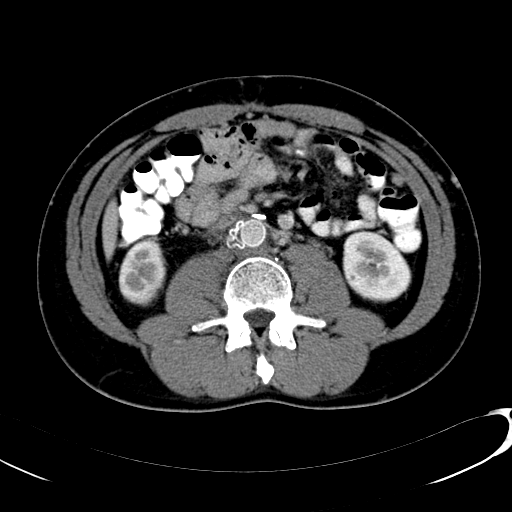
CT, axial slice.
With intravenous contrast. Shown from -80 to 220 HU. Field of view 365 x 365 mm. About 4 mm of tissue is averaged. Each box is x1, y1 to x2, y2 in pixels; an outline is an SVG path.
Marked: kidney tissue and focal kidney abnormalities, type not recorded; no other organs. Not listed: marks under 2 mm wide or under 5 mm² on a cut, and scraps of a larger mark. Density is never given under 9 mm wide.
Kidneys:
Right kidney tissue: outline M143 241H156L157 243H159L161 253L163 254L164 266L166 267V278L164 279L163 286L161 287L157 296L150 303L139 304L130 302L120 292L119 270L122 267L123 260L125 259L126 254L135 245L142 243Z; the slice crosses its lower pole. Left kidney tissue: outline M359 231H370L371 233H377L380 236L386 238L396 247V249L400 252L401 256L407 262L411 274L410 283L408 284L407 289L400 296L395 297L391 300L369 299L368 297L362 296L360 293L356 292L346 281L344 271L345 241L346 238L351 234L358 233Z, at the level of its lower pole.
No lesion is recorded in either kidney on this cut.